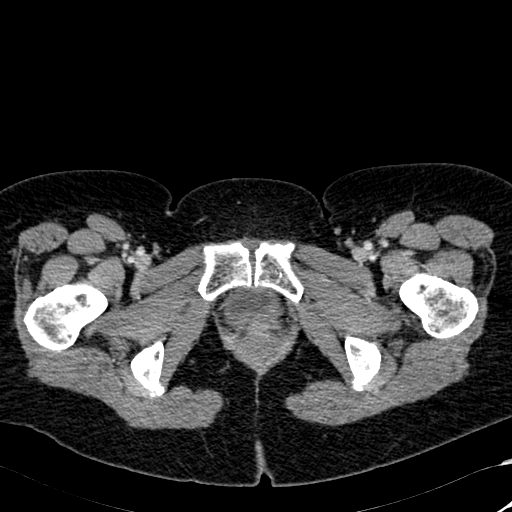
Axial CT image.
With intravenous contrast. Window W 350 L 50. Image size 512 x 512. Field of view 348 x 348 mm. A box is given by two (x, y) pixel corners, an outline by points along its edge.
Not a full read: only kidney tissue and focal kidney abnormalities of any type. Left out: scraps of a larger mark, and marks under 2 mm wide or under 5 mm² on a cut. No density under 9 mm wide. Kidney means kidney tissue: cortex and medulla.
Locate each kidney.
This slice is roughly 17 cm below the level of the kidneys and shows no kidney.
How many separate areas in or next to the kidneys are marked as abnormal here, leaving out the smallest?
None.